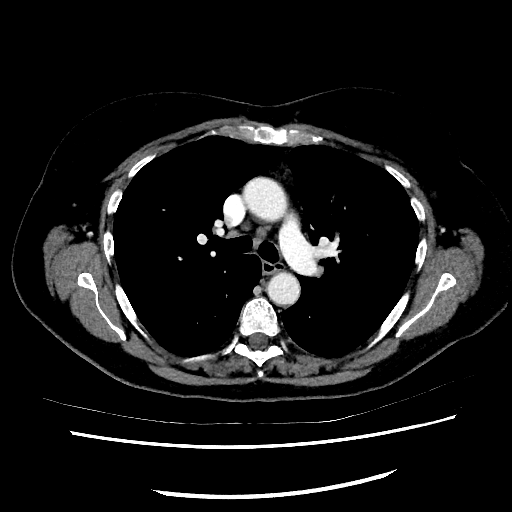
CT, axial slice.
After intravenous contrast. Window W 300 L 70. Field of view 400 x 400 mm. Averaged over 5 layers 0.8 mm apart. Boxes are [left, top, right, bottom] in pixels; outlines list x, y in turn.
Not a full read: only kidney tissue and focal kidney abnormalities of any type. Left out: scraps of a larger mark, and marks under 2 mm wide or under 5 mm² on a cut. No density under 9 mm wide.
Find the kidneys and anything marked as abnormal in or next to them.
No kidney is on this slice, which lies roughly 15 cm above the level of the kidneys.